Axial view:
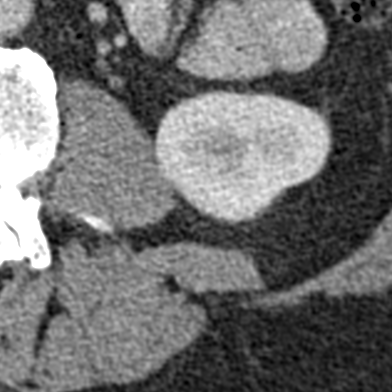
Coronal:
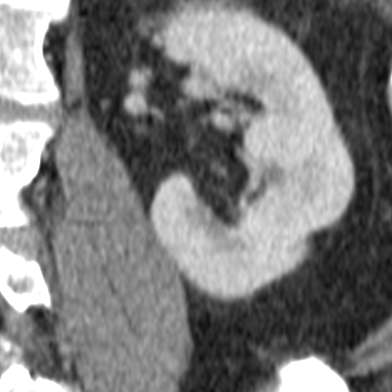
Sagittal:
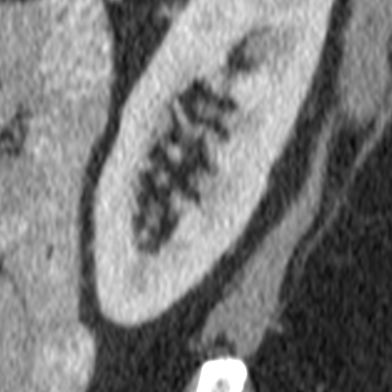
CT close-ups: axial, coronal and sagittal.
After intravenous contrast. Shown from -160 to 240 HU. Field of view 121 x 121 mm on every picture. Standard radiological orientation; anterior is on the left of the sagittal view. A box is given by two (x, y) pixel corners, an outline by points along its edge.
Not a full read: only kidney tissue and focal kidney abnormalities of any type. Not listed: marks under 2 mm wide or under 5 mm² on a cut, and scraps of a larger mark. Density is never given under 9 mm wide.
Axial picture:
Left kidney tissue: (155, 89)-(334, 226); the slice crosses its lower third.
The left kidney shows no marked lesion here.
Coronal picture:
Left kidney (147, 3)-(356, 302).
No focal abnormality is marked in the left kidney on this image.
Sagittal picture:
Left kidney tissue: (89, 0)-(337, 332) (partly outside the picture).
The left kidney shows no marked lesion here.